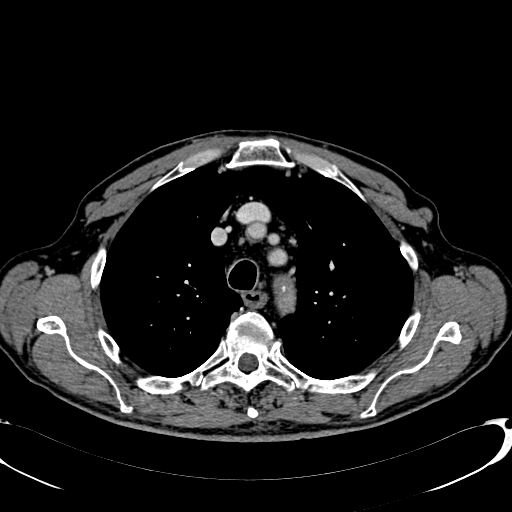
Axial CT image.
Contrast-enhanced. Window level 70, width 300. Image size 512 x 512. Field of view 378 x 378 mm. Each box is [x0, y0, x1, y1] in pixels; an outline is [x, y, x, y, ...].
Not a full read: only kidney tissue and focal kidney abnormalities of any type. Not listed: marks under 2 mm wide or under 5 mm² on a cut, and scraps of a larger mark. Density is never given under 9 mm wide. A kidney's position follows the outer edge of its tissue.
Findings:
No kidney is on this slice, which lies roughly 24 cm above the level of the kidneys.